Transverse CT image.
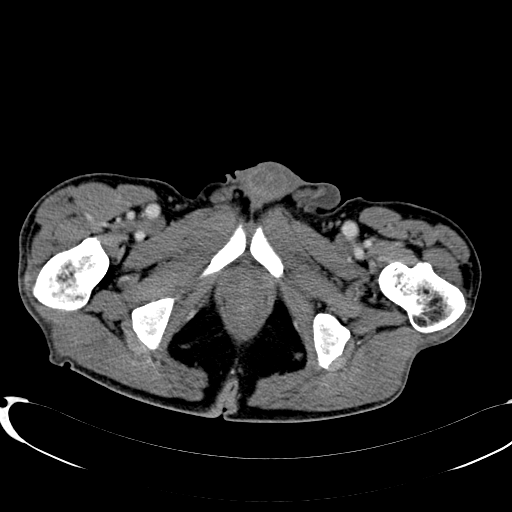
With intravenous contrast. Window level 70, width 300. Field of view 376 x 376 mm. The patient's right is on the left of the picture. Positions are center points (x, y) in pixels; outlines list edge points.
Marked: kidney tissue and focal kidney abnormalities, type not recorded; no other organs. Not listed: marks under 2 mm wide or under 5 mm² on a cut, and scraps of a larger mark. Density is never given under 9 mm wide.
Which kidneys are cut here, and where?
This slice is about 23 cm below the level of the kidneys and shows no kidney.
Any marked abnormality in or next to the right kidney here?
No.
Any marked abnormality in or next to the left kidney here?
No.